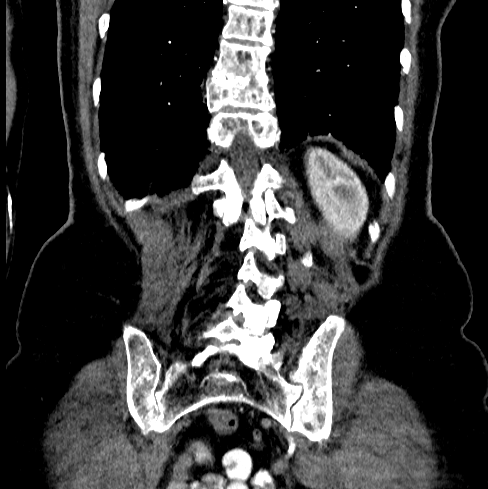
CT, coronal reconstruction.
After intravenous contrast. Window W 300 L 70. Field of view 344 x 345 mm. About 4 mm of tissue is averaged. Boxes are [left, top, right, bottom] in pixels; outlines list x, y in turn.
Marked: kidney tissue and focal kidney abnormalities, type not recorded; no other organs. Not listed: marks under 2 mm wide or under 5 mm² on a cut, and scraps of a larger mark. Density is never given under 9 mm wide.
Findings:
No right kidney on this image. Left kidney tissue: outline [313, 148, 323, 148, 330, 152, 344, 165, 353, 171, 365, 189, 368, 198, 366, 217, 361, 228, 353, 237, 346, 237, 337, 230, 326, 218, 326, 214, 323, 211, 320, 204, 314, 199, 315, 193, 309, 184, 308, 164, 309, 150].
No focal abnormality is recorded in the left kidney on this cut.